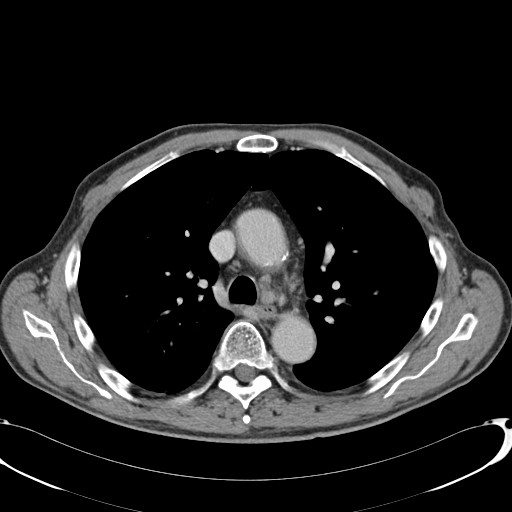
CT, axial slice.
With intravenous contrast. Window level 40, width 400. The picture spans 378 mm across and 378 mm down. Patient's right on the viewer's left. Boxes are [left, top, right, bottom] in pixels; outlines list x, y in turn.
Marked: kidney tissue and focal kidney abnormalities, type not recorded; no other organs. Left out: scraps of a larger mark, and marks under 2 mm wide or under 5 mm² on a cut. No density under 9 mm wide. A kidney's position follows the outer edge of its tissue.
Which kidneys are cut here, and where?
This slice is roughly 21 cm above the level of the kidneys and shows no kidney.
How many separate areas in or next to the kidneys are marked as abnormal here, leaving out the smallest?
None.